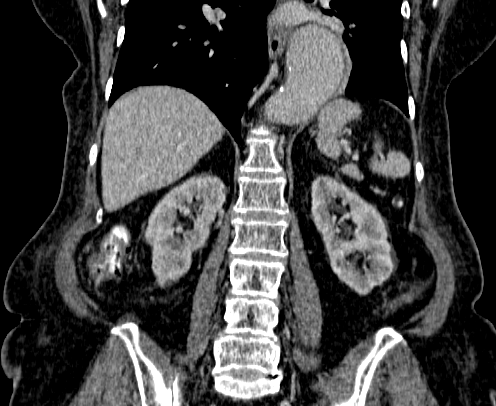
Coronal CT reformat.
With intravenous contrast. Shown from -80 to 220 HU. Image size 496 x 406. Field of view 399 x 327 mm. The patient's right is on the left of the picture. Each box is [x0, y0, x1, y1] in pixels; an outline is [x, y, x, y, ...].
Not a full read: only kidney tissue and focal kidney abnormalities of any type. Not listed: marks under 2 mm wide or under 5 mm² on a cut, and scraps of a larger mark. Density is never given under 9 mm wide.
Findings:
Right kidney tissue: outline [205, 175, 218, 177, 222, 181, 224, 185, 222, 192, 226, 194, 223, 207, 221, 211, 216, 215, 208, 229, 203, 248, 198, 253, 192, 255, 191, 257, 193, 260, 188, 272, 179, 280, 169, 280, 165, 283, 165, 287, 160, 287, 154, 274, 152, 267, 151, 249, 150, 245, 147, 242, 147, 226, 149, 218, 159, 201, 172, 188, 182, 184, 184, 181, 191, 177, 203, 177]. The left renal parenchyma is at [309, 173, 396, 298].
[{"finding": "focal lesion", "kidney": "right", "notes": "only its edge is cut here", "location": "[153, 221, 160, 227]"},
{"finding": "focal lesion", "kidney": "right", "site": "lower third", "size": "11 x 4 mm", "location": "[164, 279, 180, 286]"},
{"finding": "focal lesion", "kidney": "right", "size": "5 x 4 mm", "location": "[178, 260, 186, 268]"},
{"finding": "focal lesion", "kidney": "right", "site": "medial upper third", "size": "7 x 6 mm", "location": "[221, 185, 231, 195]"},
{"finding": "focal lesion", "kidney": "left", "notes": "under 5 mm on this cut", "location": "[318, 180, 326, 186]"},
{"finding": "focal lesion", "kidney": "left", "notes": "seen only at its margin on this cut", "location": "[332, 236, 338, 241]"},
{"finding": "focal lesion", "kidney": "left", "notes": "smaller than 5 mm in this plane", "location": "[335, 258, 342, 264]"}]